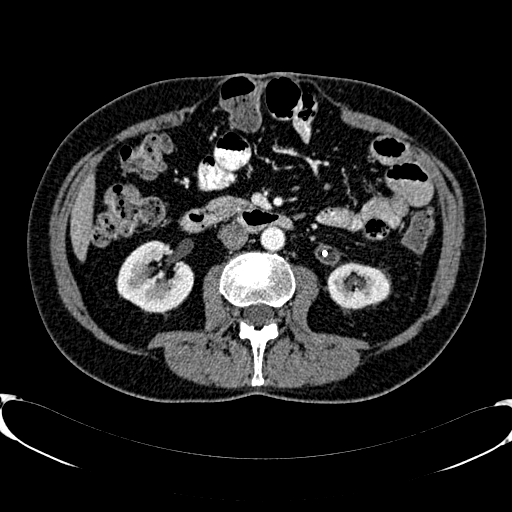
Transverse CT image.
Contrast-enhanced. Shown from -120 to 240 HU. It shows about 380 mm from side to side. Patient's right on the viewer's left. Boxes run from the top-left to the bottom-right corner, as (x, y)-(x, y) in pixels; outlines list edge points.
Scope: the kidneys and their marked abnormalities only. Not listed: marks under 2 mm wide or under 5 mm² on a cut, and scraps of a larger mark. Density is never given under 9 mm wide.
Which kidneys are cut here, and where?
Right kidney (115, 239)-(196, 315), cut through its middle third. The left renal parenchyma is at (326, 261)-(393, 311).
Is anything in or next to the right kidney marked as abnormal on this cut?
No. The right kidney shows no marked focal lesion here.
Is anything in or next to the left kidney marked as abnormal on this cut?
No. No focal lesion is recorded in the left kidney on this cut.